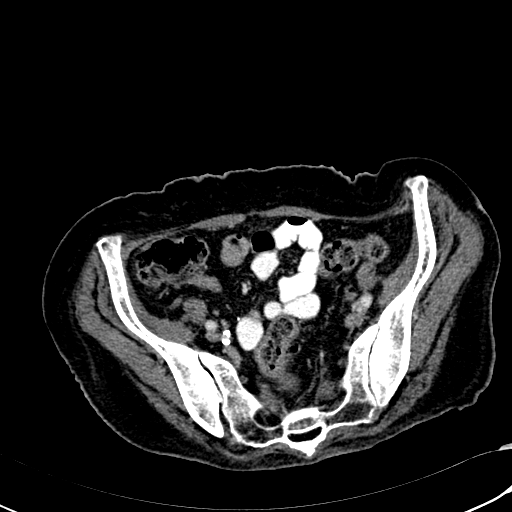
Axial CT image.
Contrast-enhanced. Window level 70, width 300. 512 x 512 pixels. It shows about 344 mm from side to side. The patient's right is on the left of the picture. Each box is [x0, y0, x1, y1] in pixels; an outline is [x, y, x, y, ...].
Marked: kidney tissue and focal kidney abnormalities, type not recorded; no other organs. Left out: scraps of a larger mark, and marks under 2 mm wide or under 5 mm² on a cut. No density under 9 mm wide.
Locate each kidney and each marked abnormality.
No kidney is on this slice, which lies roughly 8 cm below the level of the kidneys.